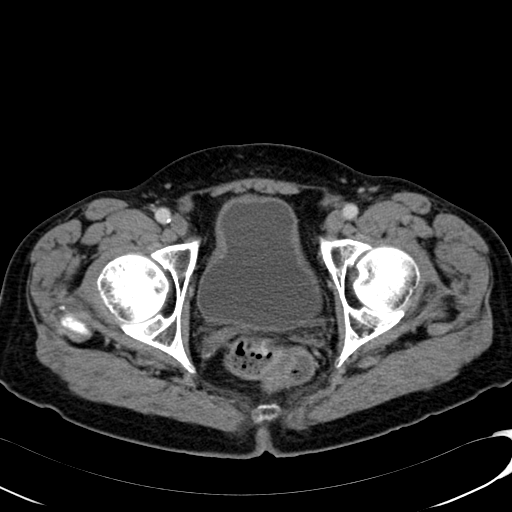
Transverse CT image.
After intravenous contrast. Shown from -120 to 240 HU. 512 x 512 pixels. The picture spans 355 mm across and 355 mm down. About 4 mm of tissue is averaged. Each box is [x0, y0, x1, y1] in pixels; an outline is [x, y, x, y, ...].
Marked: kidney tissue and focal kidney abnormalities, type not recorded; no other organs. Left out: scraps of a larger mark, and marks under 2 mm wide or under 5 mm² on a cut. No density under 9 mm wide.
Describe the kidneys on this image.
The slice lies below the level of the kidneys, by about 16 cm; no kidney tissue is cut.